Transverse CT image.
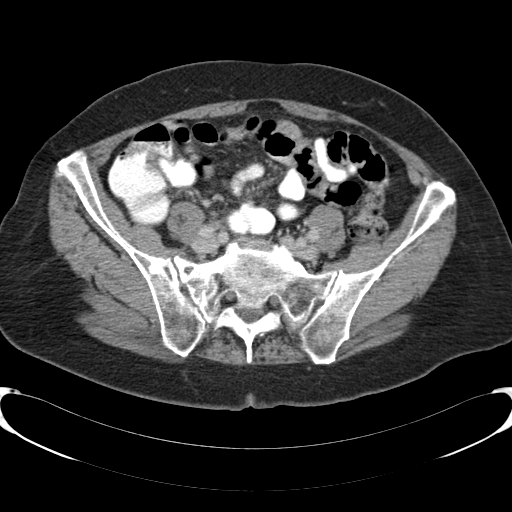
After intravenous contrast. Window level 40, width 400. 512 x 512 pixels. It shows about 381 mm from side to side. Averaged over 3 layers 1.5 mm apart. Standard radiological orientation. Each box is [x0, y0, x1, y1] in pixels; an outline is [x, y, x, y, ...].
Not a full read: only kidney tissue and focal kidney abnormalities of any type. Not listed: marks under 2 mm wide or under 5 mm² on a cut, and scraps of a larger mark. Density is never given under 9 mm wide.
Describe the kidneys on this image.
This slice is about 4 cm below the level of the kidneys and shows no kidney.